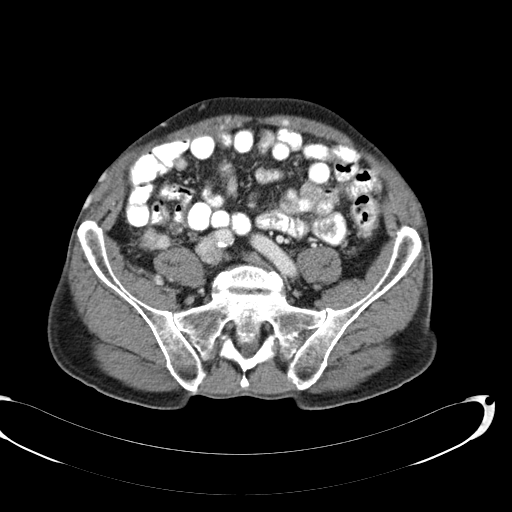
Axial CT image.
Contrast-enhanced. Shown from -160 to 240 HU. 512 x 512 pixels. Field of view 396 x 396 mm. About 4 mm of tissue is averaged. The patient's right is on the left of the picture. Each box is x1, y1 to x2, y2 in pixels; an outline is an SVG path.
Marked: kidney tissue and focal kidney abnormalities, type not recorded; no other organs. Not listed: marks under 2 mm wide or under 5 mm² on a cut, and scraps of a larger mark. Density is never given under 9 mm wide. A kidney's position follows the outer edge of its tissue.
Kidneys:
This slice is about 6 cm below the level of the kidney and shows no kidney.